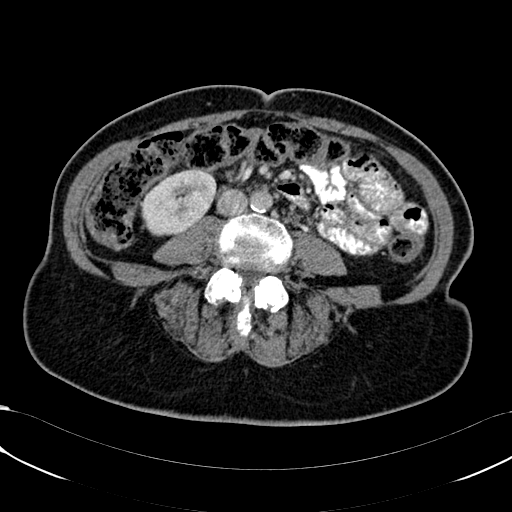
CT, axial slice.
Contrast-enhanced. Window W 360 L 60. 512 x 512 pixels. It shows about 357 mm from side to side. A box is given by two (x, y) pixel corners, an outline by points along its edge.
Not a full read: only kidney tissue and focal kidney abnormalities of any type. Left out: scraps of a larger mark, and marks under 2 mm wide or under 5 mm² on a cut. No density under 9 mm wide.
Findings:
Right kidney tissue: outline (184, 171) (204, 171) (207, 172) (210, 176) (212, 176) (216, 184) (214, 199) (210, 207) (208, 208) (207, 212) (202, 216) (202, 218) (197, 219) (189, 227) (183, 229) (182, 231) (173, 232) (172, 234) (153, 234) (151, 230) (146, 227) (146, 220) (143, 217) (143, 204) (145, 203) (146, 196) (153, 188) (155, 188) (169, 176), at the level of its lower pole. The left kidney ends at about this level.